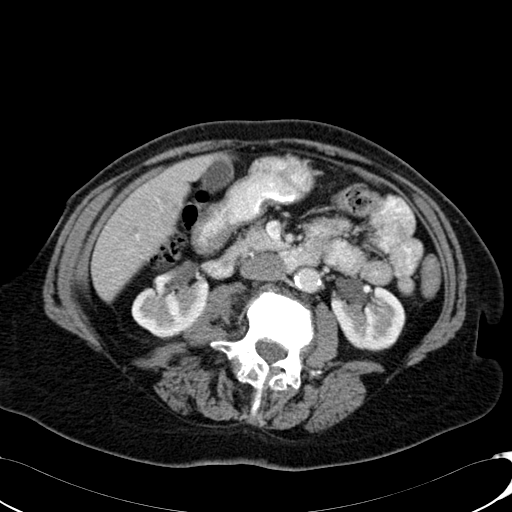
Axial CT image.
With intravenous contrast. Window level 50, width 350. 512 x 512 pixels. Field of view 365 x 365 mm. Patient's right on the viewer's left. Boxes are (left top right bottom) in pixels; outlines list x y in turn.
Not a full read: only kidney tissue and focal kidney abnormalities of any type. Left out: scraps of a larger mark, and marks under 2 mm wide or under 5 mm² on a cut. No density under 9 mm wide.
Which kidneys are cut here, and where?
Right kidney tissue: (130 277 210 340). Left kidney tissue: (329 286 407 353).
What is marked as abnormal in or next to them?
No focal lesion is recorded in the left kidney on this cut.